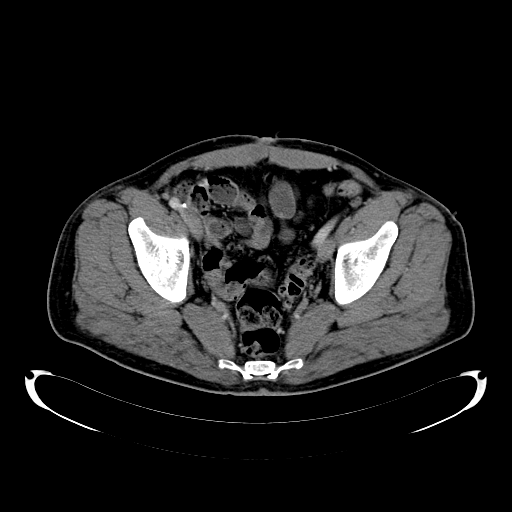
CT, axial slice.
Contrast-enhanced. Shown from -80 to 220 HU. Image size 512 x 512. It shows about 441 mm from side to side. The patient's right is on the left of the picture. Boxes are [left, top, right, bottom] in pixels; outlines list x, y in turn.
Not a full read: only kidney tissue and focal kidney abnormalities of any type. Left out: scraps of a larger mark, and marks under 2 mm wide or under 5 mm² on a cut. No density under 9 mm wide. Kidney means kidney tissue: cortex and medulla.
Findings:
This slice is about 11 cm below the level of the kidneys and shows no kidney.